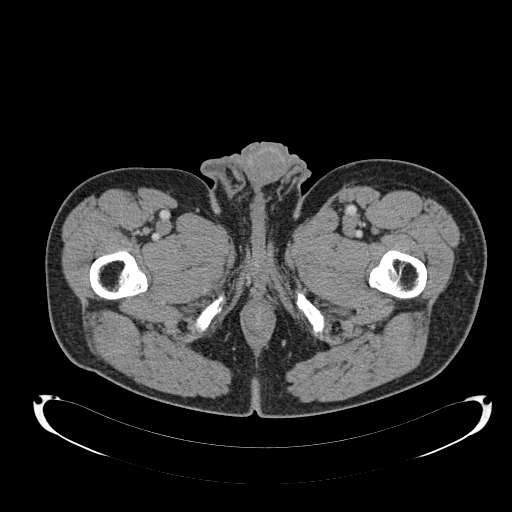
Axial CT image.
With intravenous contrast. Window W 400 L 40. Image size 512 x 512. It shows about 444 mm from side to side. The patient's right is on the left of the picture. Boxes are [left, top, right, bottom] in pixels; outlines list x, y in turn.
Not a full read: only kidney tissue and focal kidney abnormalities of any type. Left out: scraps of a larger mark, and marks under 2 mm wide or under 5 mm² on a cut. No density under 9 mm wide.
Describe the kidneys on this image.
No kidney is on this slice, which lies roughly 24 cm below the level of the kidneys.